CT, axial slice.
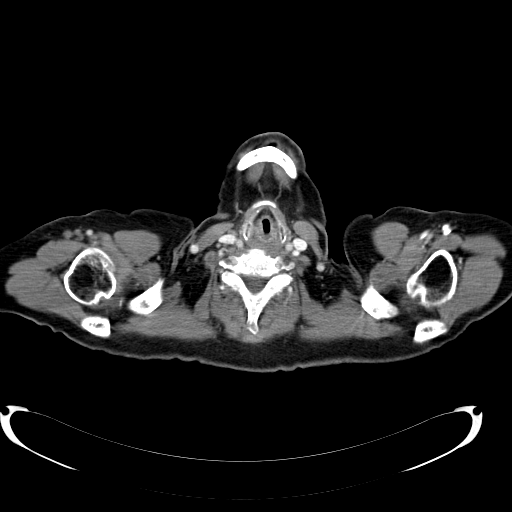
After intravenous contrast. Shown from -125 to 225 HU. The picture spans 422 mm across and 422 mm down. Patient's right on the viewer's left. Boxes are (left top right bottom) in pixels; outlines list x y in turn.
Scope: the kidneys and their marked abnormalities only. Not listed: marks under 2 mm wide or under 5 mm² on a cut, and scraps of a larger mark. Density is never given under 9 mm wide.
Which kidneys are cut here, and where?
This slice is roughly 25 cm above the level of the kidneys and shows no kidney.
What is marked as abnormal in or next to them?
None.